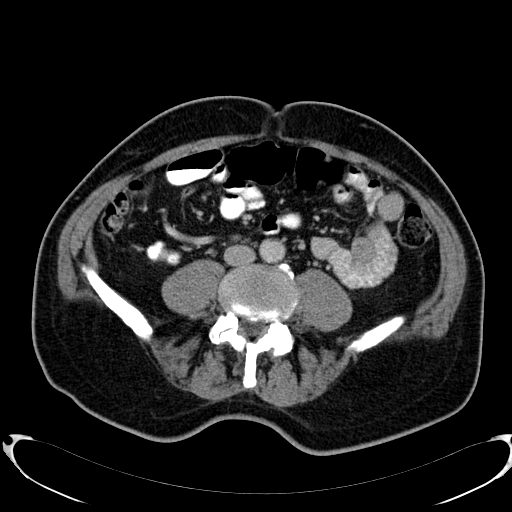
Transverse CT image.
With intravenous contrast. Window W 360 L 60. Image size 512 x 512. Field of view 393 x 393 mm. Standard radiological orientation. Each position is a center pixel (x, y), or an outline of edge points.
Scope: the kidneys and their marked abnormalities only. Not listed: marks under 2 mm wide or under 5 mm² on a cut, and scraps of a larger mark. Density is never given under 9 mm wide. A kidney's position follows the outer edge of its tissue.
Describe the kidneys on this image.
No kidney is on this slice, which lies less than 3 cm below the level of the kidneys.